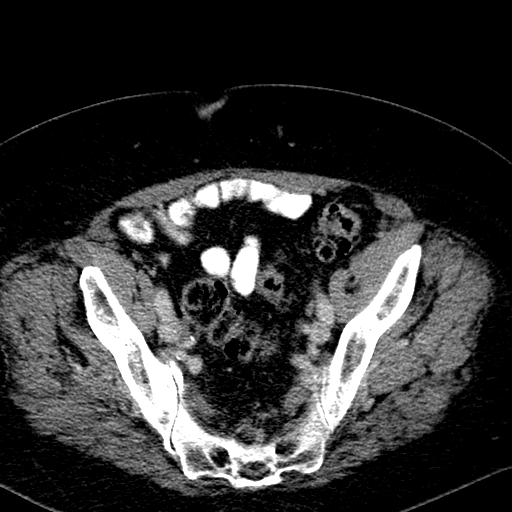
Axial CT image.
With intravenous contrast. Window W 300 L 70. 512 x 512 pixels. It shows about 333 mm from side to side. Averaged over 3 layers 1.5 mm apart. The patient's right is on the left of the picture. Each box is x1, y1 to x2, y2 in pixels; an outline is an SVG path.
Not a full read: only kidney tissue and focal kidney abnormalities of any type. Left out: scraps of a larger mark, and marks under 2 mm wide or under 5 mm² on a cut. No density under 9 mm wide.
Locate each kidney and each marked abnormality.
This slice is about 10 cm below the level of the kidneys and shows no kidney.